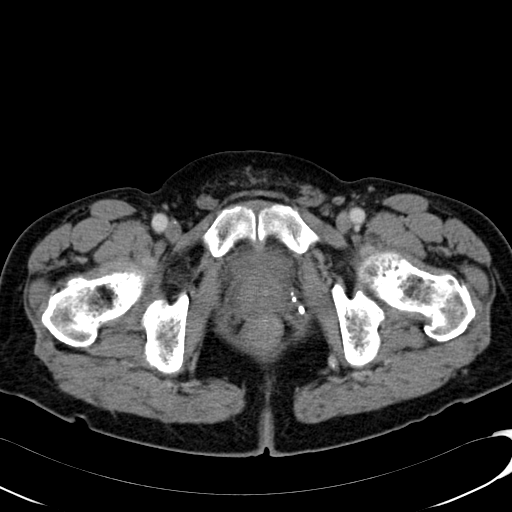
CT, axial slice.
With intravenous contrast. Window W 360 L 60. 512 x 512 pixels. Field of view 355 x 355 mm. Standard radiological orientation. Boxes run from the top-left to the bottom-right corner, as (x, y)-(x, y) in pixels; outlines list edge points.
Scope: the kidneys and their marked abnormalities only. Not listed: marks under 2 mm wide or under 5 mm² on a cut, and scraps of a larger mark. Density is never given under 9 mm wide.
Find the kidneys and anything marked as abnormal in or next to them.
This slice is about 18 cm below the level of the kidneys and shows no kidney.